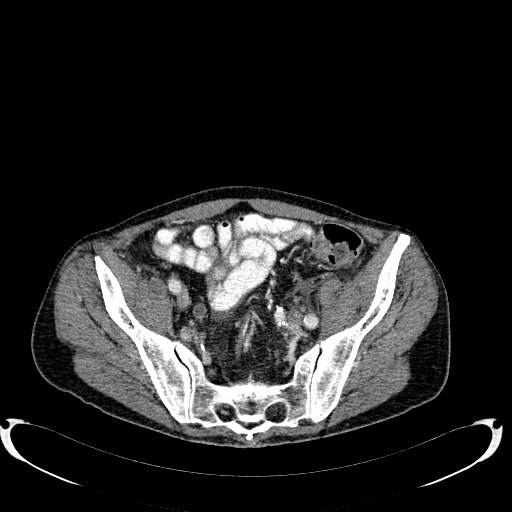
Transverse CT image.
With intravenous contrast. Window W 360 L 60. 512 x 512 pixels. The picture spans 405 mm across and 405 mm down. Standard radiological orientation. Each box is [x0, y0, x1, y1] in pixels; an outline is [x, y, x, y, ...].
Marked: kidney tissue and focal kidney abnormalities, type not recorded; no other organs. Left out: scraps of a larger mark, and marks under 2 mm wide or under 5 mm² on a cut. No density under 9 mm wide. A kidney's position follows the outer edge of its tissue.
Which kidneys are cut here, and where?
No kidney is on this slice, which lies roughly 8 cm below the level of the kidney.
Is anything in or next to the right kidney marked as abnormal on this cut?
No.
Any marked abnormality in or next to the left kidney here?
No.